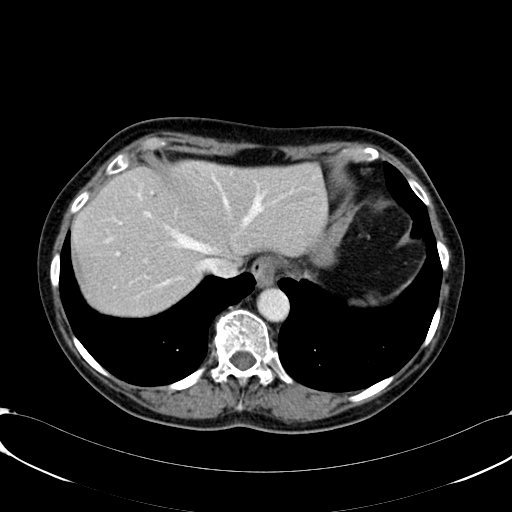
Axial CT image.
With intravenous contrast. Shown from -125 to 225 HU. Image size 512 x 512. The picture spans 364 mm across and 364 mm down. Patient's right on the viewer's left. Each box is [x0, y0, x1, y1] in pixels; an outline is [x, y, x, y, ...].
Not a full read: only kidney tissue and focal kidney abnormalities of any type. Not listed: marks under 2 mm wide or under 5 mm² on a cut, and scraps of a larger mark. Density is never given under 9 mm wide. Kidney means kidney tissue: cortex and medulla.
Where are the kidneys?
No kidney is on this slice, which lies roughly 6 cm above the level of the kidneys.
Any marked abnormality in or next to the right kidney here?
No.
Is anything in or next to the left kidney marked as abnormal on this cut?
No.